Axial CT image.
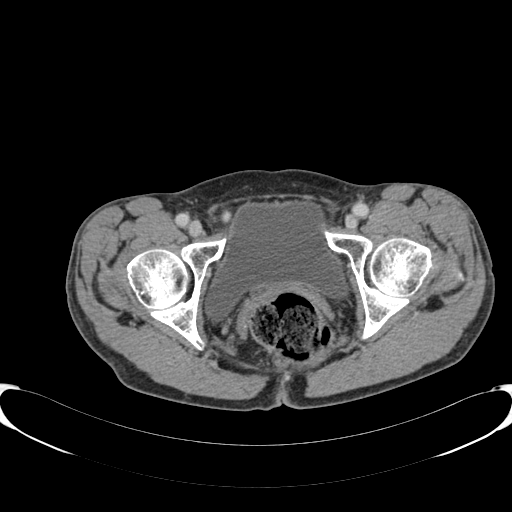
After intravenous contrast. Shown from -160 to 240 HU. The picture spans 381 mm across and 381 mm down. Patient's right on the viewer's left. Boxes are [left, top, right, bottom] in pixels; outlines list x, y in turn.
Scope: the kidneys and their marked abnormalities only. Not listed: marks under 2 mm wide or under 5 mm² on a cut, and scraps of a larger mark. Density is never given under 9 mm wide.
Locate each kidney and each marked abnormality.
No kidney is on this slice, which lies about 14 cm below the level of the kidneys.